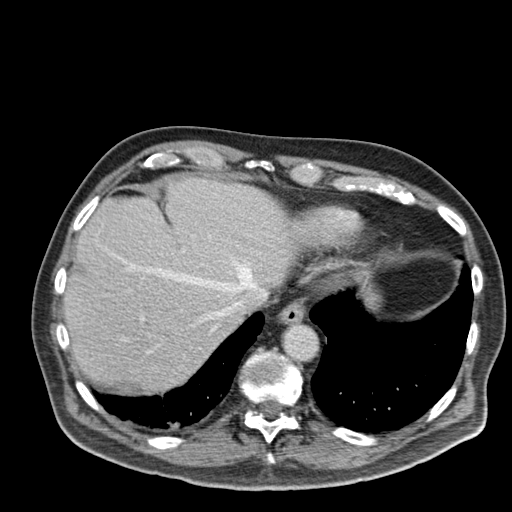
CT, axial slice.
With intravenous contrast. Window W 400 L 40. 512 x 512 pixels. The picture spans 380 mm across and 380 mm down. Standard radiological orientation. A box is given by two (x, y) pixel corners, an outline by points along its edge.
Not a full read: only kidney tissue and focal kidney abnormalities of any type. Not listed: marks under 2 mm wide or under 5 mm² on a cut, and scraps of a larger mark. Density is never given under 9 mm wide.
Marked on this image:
The slice lies above the level of the kidney, by roughly 5 cm; no kidney tissue is cut.